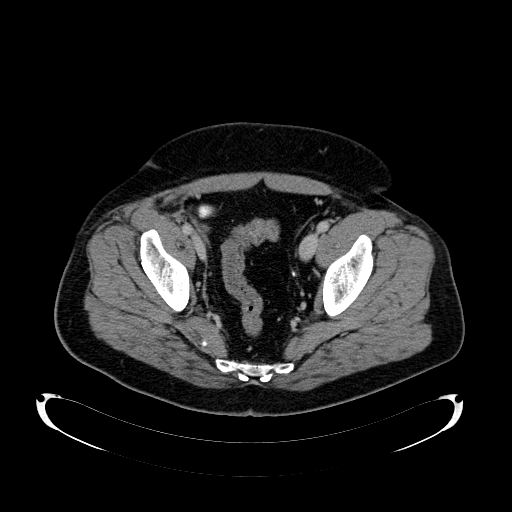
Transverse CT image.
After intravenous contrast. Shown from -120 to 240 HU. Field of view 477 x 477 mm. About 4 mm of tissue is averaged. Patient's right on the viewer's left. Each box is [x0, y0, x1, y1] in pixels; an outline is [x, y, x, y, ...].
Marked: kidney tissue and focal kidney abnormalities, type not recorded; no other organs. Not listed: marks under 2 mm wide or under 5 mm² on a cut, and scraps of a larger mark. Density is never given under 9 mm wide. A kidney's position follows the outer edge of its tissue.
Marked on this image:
This slice is about 16 cm below the level of the kidneys and shows no kidney.